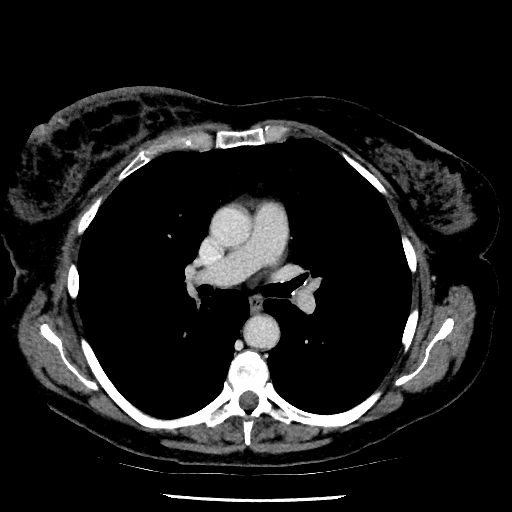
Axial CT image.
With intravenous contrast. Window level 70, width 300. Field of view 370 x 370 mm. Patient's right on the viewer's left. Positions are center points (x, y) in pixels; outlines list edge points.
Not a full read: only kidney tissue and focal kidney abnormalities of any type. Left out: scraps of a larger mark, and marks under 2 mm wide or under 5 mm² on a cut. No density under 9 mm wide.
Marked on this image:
This slice is about 15 cm above the level of the kidneys and shows no kidney.